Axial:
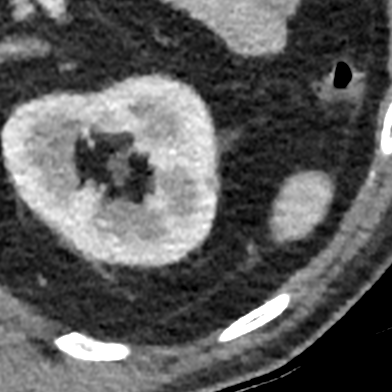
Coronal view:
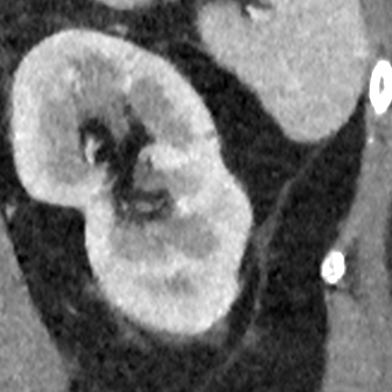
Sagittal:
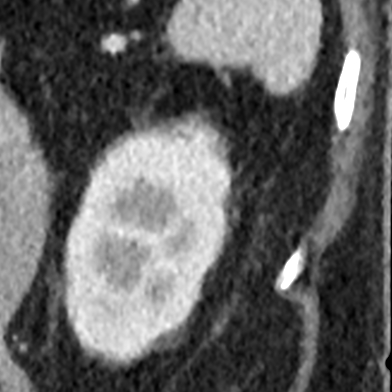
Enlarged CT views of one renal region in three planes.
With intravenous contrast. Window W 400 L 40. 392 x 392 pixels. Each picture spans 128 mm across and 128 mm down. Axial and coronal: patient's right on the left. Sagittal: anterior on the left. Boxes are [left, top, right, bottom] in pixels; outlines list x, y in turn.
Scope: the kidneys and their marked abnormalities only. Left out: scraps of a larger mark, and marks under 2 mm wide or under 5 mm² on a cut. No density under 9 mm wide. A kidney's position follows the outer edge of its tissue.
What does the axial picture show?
The left renal parenchyma is at [0, 73, 221, 269].
- The left kidney has a focal abnormality of 0.7 x 0.5 cm, lateral part, at [204, 170, 222, 196].
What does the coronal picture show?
Left kidney [8, 23, 256, 340].
Left renal focal abnormality, at [204, 128, 222, 142]; smaller than 5 mm in this plane.
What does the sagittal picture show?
The left renal parenchyma is at [61, 117, 235, 367].
Focal abnormality of the left kidney, 0.6 x 0.3 cm, at [171, 129, 194, 142].
The focal abnormality at [204, 170, 222, 196] (axial), [204, 128, 222, 142] (coronal) and [171, 129, 194, 142] (sagittal) is one and the same: left kidney, lateral middle third, 5 mm wide, 7 mm deep and 3 mm tall on these cuts.